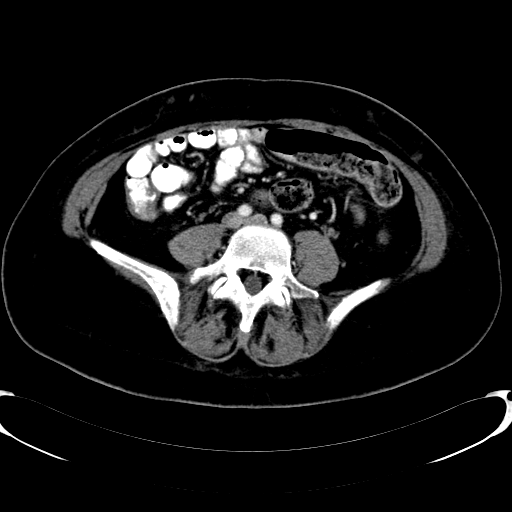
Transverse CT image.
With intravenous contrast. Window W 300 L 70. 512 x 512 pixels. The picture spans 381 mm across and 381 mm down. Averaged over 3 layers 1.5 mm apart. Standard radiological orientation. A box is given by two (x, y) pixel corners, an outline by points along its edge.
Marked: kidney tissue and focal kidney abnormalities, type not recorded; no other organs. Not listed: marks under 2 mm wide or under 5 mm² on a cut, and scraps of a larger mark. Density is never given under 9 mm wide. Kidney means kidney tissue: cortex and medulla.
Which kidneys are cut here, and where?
This slice is about 3 cm below the level of the kidneys and shows no kidney.
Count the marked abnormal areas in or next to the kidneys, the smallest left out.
None.